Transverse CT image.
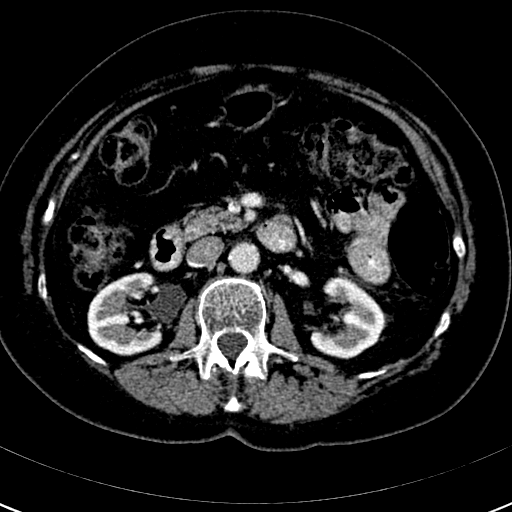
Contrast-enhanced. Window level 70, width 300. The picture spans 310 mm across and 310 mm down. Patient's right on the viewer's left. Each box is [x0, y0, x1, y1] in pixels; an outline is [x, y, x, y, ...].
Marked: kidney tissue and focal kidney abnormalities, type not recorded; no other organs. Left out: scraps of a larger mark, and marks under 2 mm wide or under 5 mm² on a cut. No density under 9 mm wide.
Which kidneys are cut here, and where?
Right kidney [85, 272, 164, 356], at the level of its middle third. Left kidney tissue: [308, 276, 387, 360]; the slice crosses its middle third.
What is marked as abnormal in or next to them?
The right kidney shows no marked focal lesion here.